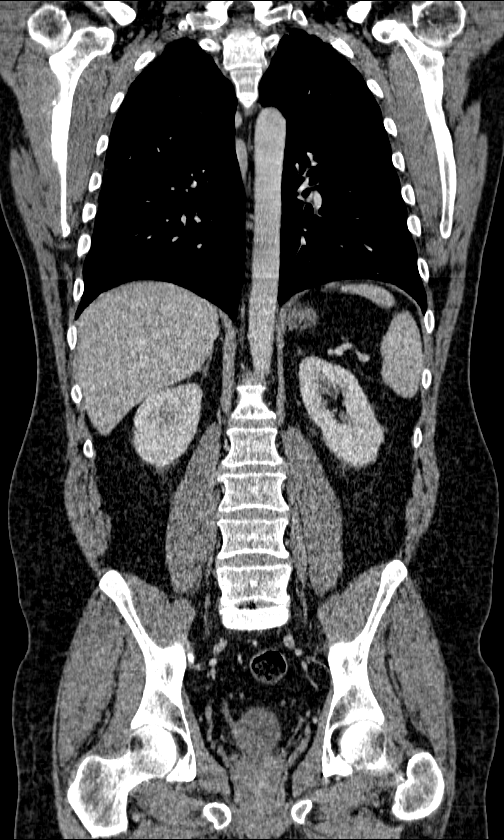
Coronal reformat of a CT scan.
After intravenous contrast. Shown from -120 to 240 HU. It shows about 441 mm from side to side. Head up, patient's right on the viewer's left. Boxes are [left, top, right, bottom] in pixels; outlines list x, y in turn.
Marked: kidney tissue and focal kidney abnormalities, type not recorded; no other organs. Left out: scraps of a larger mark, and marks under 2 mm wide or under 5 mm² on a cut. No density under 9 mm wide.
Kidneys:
Right kidney tissue: [130, 379, 204, 467]. Left kidney tissue: [297, 353, 386, 467].
No focal abnormality is marked in either kidney on this image.